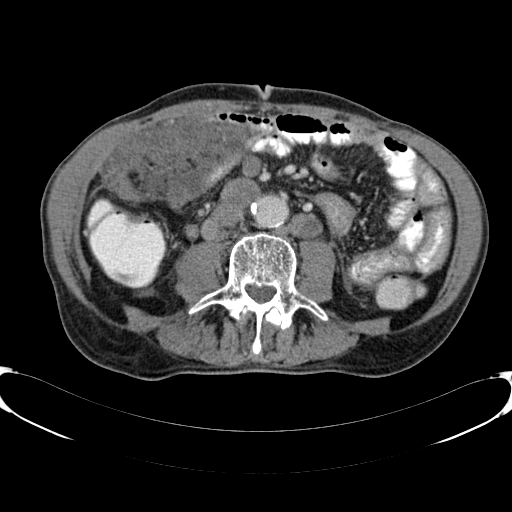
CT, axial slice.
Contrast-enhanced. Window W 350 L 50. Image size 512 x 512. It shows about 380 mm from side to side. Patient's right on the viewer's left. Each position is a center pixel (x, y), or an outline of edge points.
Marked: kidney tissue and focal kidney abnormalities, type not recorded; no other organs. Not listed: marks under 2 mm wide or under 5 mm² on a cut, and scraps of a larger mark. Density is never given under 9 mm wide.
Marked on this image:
The slice lies below the level of the kidneys, by about 3 cm; no kidney tissue is cut.